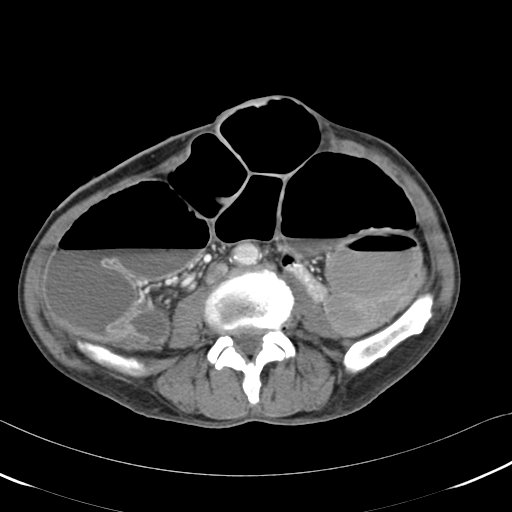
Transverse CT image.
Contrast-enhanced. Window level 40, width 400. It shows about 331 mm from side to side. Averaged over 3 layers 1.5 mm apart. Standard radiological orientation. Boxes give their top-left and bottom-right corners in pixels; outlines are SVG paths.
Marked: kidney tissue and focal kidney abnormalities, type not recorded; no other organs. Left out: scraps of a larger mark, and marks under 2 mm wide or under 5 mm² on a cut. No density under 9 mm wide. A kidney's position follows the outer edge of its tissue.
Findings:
The slice lies below the level of the kidneys, by about 5 cm; no kidney tissue is cut.